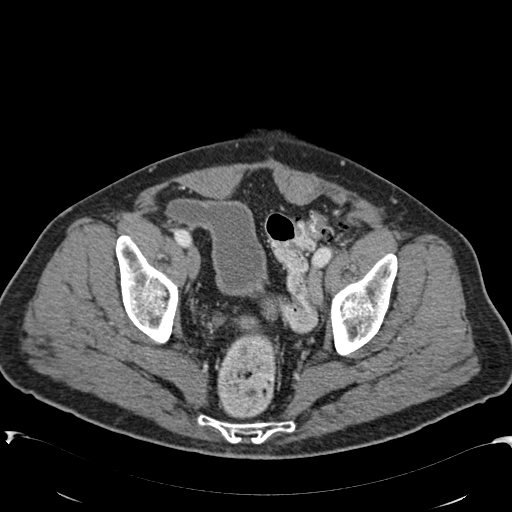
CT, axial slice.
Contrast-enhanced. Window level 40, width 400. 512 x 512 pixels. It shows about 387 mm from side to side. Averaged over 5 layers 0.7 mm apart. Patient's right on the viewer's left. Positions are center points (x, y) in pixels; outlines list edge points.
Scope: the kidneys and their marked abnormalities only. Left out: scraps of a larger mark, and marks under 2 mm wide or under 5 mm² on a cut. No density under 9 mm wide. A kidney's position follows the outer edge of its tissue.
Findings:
No kidney is on this slice, which lies about 14 cm below the level of the kidneys.